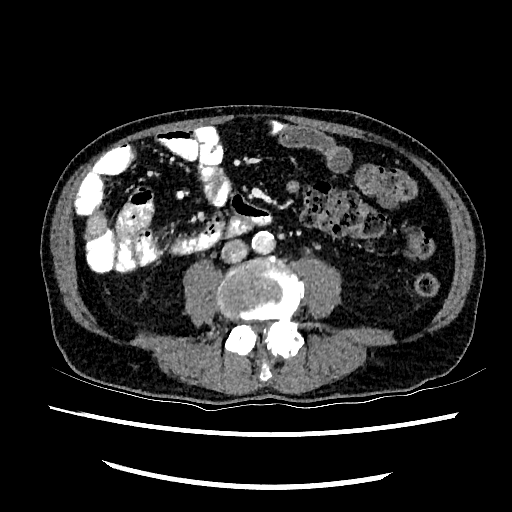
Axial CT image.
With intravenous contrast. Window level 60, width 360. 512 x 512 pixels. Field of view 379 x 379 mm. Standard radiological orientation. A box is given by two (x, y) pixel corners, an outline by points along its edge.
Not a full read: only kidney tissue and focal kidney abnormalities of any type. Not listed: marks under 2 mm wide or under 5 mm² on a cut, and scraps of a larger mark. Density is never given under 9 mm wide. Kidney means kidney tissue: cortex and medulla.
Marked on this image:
This slice is less than 3 cm below the level of the kidneys and shows no kidney.